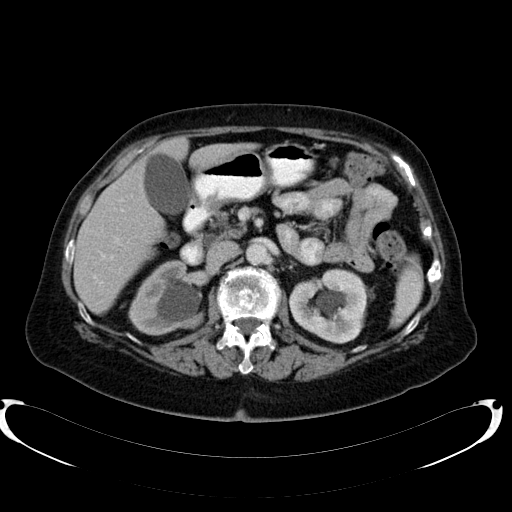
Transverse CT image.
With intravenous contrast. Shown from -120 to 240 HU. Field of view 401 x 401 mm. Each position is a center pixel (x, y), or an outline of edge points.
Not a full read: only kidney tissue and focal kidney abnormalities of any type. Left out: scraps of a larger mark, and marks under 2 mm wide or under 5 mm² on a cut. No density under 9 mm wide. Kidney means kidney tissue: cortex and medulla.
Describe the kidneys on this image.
Right kidney tissue: outline (169, 261) (180, 262) (182, 264) (184, 262) (185, 269) (187, 273) (186, 272) (182, 278) (179, 278) (171, 282) (167, 286) (164, 295) (160, 301) (160, 313) (163, 317) (175, 322) (183, 322) (198, 314) (203, 315) (203, 320) (201, 324) (195, 329) (177, 328) (163, 335) (145, 334) (142, 331) (140, 331) (131, 321) (130, 309) (132, 302) (135, 299) (140, 287) (148, 277) (160, 266), cut through its middle third. Left kidney tissue: outline (331, 269) (342, 269) (343, 271) (354, 273) (355, 275) (361, 278) (365, 285) (366, 308) (363, 320) (363, 328) (361, 329) (359, 336) (349, 342) (337, 343) (324, 340) (323, 338) (301, 327) (292, 317) (290, 310) (290, 295) (297, 283) (312, 282) (315, 286) (319, 288) (312, 299) (309, 301) (309, 307) (315, 313) (319, 314) (321, 317) (325, 319) (334, 318) (338, 309) (341, 309) (343, 307) (343, 298) (340, 292) (329, 290) (322, 281) (324, 273) (330, 271).
No focal abnormality is marked in either kidney on this image.